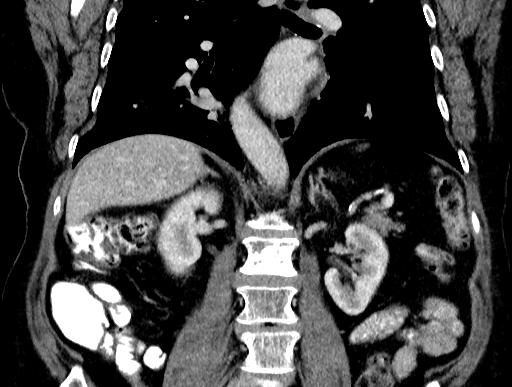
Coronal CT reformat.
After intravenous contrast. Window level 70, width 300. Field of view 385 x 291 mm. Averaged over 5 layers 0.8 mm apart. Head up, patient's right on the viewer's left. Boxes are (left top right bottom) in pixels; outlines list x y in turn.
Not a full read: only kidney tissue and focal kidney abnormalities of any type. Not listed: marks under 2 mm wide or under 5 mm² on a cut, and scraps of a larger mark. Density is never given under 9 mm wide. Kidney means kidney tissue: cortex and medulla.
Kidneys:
Right kidney (155 185 224 276). Left kidney (323 222 391 316).
No focal abnormality is marked in either kidney on this image.